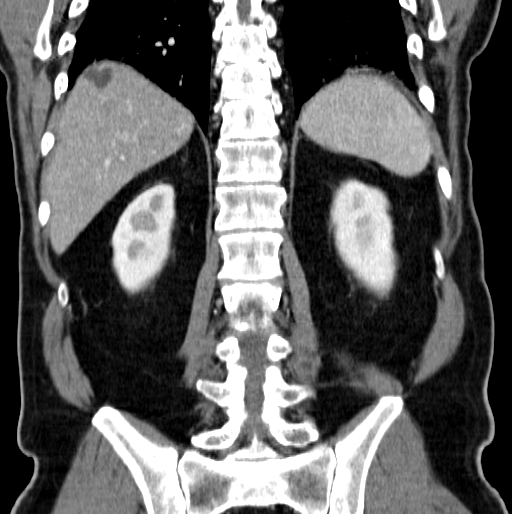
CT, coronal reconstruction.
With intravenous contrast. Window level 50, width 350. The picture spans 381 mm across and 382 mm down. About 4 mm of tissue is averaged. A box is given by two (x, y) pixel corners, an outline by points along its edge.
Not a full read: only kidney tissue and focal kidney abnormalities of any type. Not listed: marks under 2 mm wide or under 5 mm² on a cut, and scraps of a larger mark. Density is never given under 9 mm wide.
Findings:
Right kidney tissue: (111, 181)-(176, 293). The left renal parenchyma is at (330, 178)-(398, 293).
[{"finding": "abnormality", "kidney": "left", "size": "5 x 4 mm", "location": "(364, 214)-(373, 221)"}]
The right kidney shows no marked abnormality here.